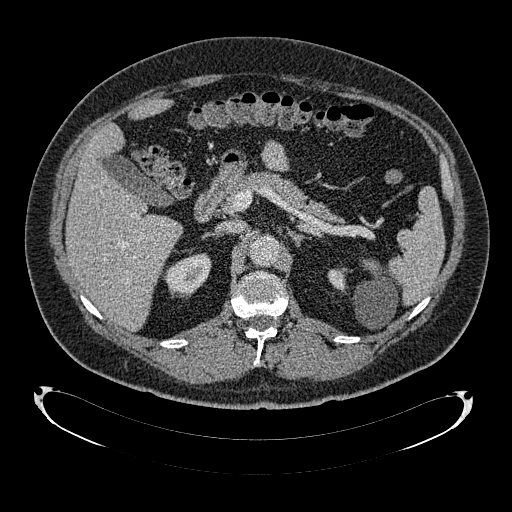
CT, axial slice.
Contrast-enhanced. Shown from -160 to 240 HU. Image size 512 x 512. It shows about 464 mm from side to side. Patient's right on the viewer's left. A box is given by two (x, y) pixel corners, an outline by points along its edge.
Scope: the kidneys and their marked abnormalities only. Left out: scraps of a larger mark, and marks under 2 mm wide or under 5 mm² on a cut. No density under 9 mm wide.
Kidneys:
Right kidney tissue: outline (195, 255) (205, 255) (210, 259) (209, 277) (200, 285) (197, 291) (191, 294) (181, 295) (171, 291) (167, 284) (168, 270) (175, 263); the slice crosses its upper third. Left kidney tissue: outline (332, 269) (336, 269) (343, 274) (345, 282) (345, 289) (344, 290) (338, 290) (329, 280) (329, 272).
Lesion of the left kidney, 4.9 x 4.1 cm, outline (377, 276) (384, 276) (392, 280) (397, 290) (398, 303) (395, 309) (396, 312) (390, 321) (380, 328) (369, 329) (358, 320) (355, 311) (355, 301) (352, 299) (355, 294) (357, 286) (365, 281) (371, 281); on this cut it lies apart from the kidney tissue, which it reaches on other slices; attenuation near 5 HU, near water density.
The right kidney shows no marked lesion here.